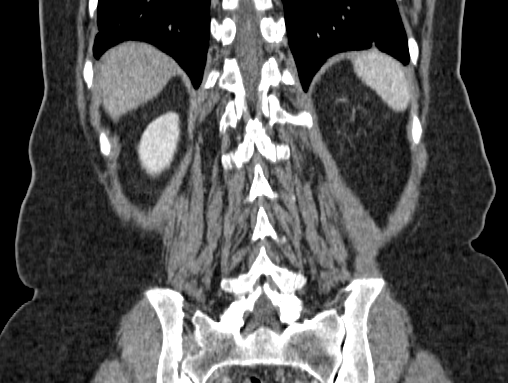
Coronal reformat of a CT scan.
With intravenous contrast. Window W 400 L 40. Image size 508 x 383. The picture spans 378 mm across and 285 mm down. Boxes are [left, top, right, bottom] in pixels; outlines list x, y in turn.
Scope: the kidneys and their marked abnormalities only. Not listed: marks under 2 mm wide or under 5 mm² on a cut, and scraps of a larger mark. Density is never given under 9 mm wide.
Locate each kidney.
Right kidney tissue: [138, 109, 181, 171]. No left kidney on this image.
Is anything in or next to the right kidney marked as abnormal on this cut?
No. No focal abnormality is marked in the right kidney on this image.
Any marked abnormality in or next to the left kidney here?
No.